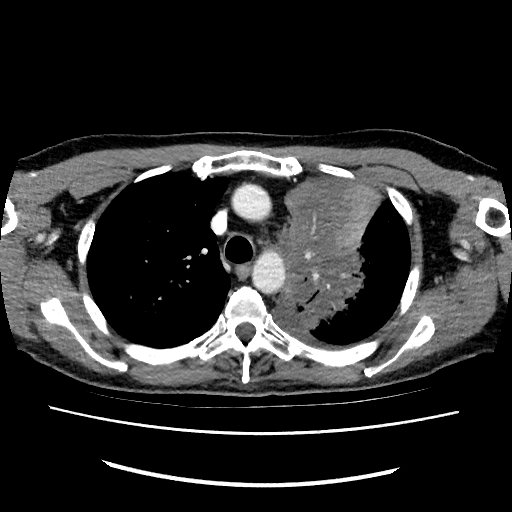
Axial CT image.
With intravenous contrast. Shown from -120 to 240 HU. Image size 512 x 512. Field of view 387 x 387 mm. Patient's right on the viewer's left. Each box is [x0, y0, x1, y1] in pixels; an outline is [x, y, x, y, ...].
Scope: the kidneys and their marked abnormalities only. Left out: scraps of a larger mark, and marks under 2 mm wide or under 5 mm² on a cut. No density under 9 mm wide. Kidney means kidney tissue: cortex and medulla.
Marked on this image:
The slice lies above the level of the kidney, by roughly 20 cm; no kidney tissue is cut.